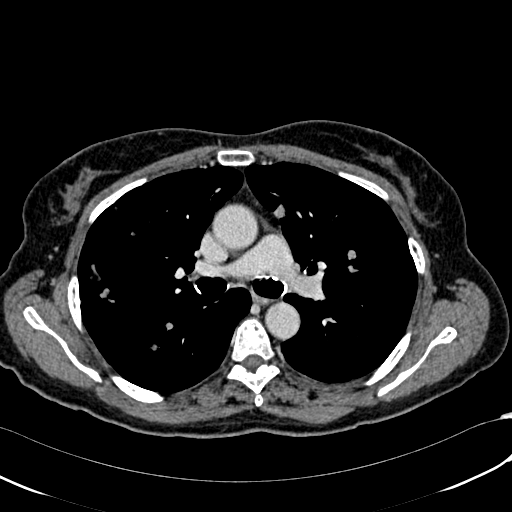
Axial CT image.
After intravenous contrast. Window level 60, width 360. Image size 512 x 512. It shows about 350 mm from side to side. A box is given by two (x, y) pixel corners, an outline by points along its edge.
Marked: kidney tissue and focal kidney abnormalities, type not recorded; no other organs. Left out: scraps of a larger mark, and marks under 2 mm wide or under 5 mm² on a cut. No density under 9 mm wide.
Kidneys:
No kidney is on this slice, which lies about 17 cm above the level of the kidneys.